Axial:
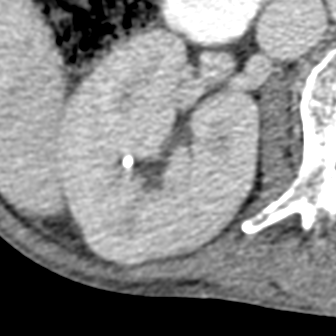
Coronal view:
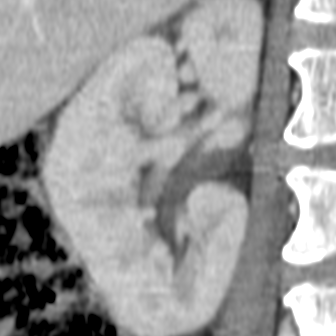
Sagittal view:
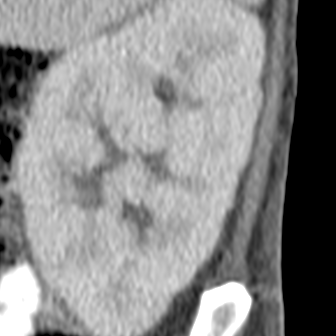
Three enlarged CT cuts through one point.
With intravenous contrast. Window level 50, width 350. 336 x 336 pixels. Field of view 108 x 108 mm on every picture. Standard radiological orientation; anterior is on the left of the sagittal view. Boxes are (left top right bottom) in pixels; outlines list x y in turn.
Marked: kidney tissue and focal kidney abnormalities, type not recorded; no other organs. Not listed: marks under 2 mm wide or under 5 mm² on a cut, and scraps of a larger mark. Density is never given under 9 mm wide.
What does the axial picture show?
Right kidney tissue: outline (152 30 163 30 175 35 182 42 186 56 186 67 182 75 175 82 175 89 168 103 168 107 173 111 173 129 170 138 159 149 158 157 138 159 128 155 122 161 122 170 128 171 135 178 142 178 141 188 144 192 148 194 150 192 161 192 163 190 163 177 173 163 175 148 177 146 184 146 186 148 191 148 193 146 191 114 207 100 228 92 237 92 248 97 258 111 256 161 254 163 254 173 251 178 251 187 247 195 240 202 233 216 211 238 198 247 183 250 179 254 175 254 171 257 124 264 103 256 87 242 85 232 71 210 71 203 66 193 66 186 59 170 57 128 64 111 71 104 80 86 120 48 134 39 143 37), at the level of its mid portion.
No focal lesion is recorded in the right kidney on this cut.
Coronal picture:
Right kidney tissue: outline (205 0 251 0 259 6 261 9 261 30 258 39 257 77 247 102 236 111 214 101 196 79 179 76 177 78 175 85 176 92 171 100 170 106 170 123 161 127 138 126 136 128 138 132 147 135 154 150 154 155 145 162 138 173 137 201 153 211 153 220 147 229 153 238 165 242 169 247 170 253 174 255 185 255 187 253 188 240 177 240 177 219 186 208 194 188 200 184 207 182 218 183 230 187 241 195 246 210 246 222 235 269 215 313 197 330 190 330 178 335 143 335 127 329 121 321 116 319 109 302 89 267 79 255 71 249 70 243 62 230 52 193 44 174 61 117 71 102 113 53 145 37 155 37 167 42 180 67 189 52 188 42 184 31 184 19).
No focal lesion is recorded in the right kidney on this cut.
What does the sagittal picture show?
Right kidney tissue: outline (162 0 219 0 235 4 243 11 256 17 263 28 265 44 264 62 261 72 261 108 257 117 249 153 221 225 219 236 214 241 208 258 195 268 188 284 169 302 162 314 139 335 100 335 93 334 83 324 69 302 49 284 39 266 23 221 23 193 16 180 16 163 41 86 49 72 64 54 78 46 123 30 135 18).
No focal lesion is recorded in the right kidney on this cut.